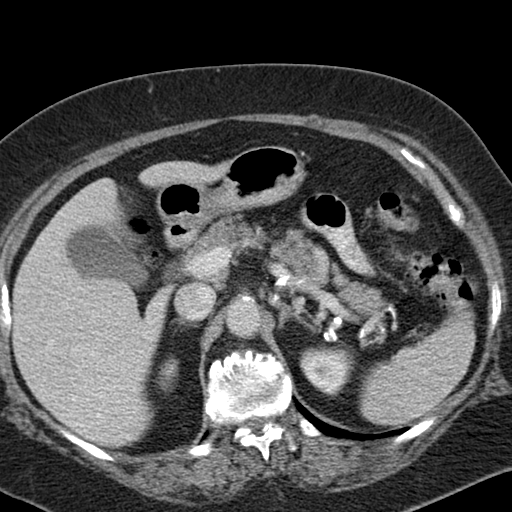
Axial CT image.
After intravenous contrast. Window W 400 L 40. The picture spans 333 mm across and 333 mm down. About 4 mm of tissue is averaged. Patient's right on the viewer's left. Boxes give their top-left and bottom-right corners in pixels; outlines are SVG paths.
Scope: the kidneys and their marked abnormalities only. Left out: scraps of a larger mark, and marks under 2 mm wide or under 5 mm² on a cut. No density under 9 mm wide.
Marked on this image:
The right renal parenchyma is at x1=160 y1=356 x2=180 y2=387, cut through its upper third. The left renal parenchyma is at x1=298 y1=347 x2=353 y2=396, at the level of its upper third.
No focal abnormality is marked in the right kidney on this image.